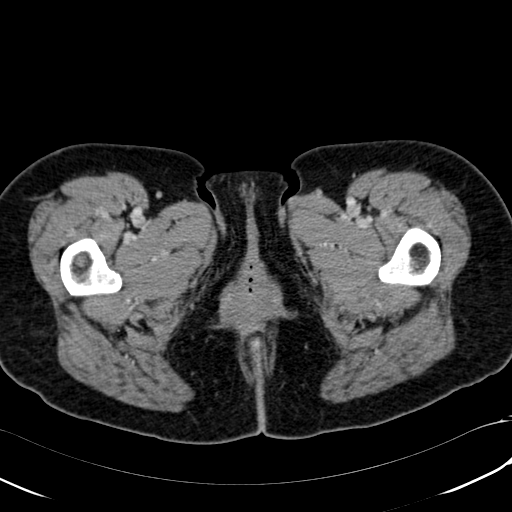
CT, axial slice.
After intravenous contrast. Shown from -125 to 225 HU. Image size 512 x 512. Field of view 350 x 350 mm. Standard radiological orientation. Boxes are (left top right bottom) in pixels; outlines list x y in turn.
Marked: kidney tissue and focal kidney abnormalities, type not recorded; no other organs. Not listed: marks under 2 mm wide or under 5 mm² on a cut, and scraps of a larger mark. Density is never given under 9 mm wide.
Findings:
The slice lies below the level of the kidneys, by about 22 cm; no kidney tissue is cut.